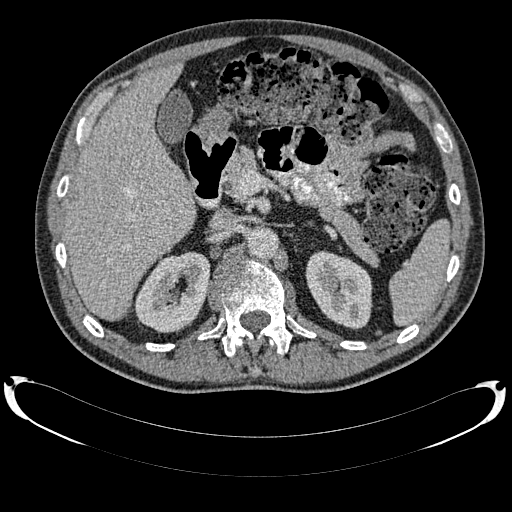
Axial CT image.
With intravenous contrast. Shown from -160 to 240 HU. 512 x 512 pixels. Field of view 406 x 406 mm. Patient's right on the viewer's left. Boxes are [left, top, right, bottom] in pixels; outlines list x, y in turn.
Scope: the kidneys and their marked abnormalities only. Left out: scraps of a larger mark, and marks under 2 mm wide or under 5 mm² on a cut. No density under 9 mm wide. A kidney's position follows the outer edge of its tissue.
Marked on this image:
Right kidney [134, 251, 212, 335]. Left kidney [305, 250, 374, 331], cut through its upper pole.
No focal abnormality is marked in either kidney on this image.